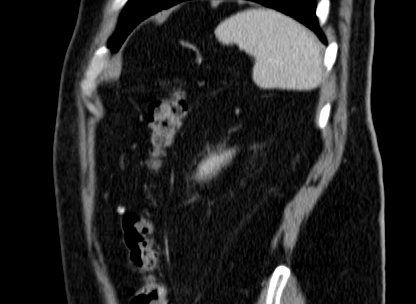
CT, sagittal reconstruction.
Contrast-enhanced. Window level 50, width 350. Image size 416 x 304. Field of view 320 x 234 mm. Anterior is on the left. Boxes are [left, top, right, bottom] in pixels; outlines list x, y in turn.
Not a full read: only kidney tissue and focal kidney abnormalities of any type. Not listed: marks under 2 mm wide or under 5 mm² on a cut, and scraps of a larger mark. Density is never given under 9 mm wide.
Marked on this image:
The left renal parenchyma is at [197, 152, 231, 179].
The left kidney shows no marked focal lesion here.